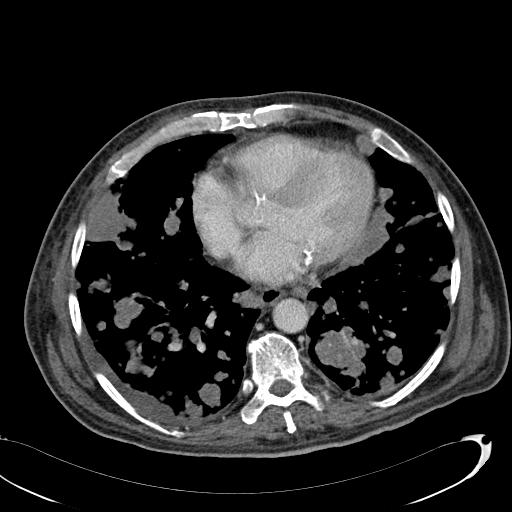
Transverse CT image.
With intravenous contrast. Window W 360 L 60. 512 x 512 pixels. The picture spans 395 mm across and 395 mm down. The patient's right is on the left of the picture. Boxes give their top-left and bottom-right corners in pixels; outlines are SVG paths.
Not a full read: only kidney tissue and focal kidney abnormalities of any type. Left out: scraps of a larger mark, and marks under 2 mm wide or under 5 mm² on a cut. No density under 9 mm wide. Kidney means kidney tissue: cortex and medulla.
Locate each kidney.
The slice lies above the level of the kidneys, by about 8 cm; no kidney tissue is cut.
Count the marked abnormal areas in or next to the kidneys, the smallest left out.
None.